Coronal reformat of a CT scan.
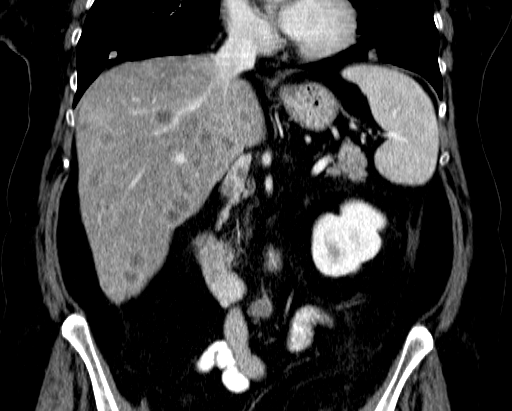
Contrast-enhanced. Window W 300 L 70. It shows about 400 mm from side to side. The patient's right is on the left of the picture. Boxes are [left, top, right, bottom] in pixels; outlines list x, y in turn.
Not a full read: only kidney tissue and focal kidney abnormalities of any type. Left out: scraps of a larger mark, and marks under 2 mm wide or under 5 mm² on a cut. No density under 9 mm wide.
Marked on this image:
The right kidney is not seen on this cut. Left kidney tissue: outline [353, 201, 360, 201, 371, 206, 384, 217, 385, 224, 383, 228, 379, 231, 382, 246, 375, 256, 370, 260, 364, 262, 356, 272, 344, 277, 327, 276, 317, 268, 313, 257, 314, 228, 316, 223, 322, 216, 327, 214, 338, 215, 346, 204, 351, 203].
No focal abnormality is marked in the left kidney on this image.